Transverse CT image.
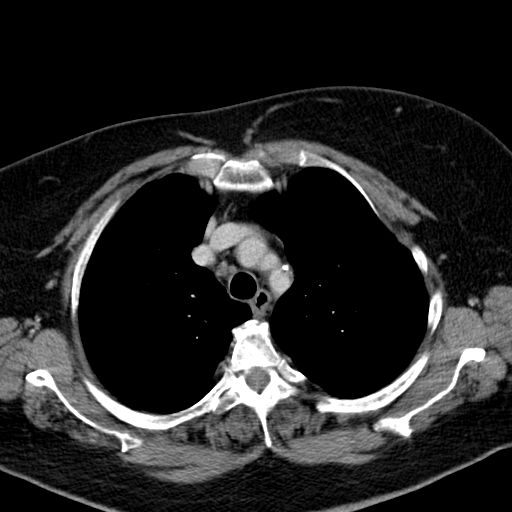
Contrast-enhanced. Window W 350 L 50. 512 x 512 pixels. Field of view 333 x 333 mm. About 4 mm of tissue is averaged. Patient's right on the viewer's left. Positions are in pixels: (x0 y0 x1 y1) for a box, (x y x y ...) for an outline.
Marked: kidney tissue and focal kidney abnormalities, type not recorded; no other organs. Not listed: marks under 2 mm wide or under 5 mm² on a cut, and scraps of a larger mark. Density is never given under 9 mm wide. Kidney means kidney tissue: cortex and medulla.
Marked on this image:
This slice is about 20 cm above the level of the kidneys and shows no kidney.